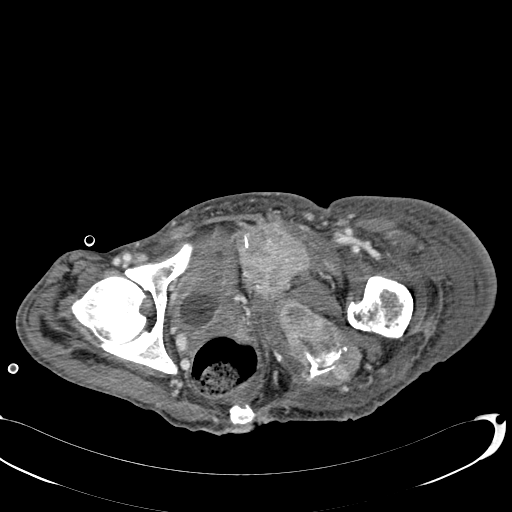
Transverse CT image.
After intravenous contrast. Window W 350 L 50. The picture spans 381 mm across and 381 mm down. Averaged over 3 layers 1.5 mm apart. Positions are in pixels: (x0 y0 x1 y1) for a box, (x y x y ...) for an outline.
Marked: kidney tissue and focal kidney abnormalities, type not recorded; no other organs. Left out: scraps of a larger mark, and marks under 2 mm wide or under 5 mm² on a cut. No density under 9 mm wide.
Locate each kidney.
The slice lies below the level of the kidney, by about 13 cm; no kidney tissue is cut.
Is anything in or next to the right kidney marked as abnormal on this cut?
No.
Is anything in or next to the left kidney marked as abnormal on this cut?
No.